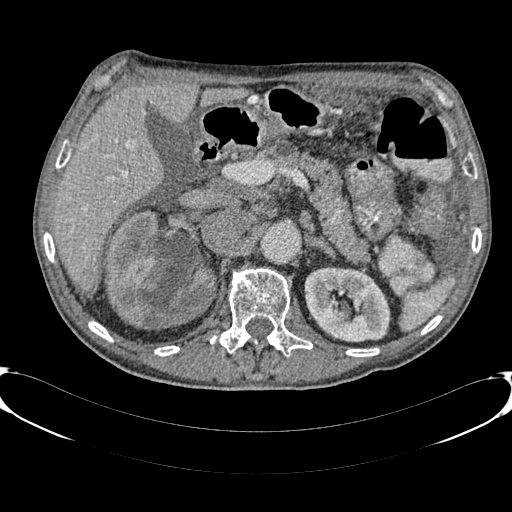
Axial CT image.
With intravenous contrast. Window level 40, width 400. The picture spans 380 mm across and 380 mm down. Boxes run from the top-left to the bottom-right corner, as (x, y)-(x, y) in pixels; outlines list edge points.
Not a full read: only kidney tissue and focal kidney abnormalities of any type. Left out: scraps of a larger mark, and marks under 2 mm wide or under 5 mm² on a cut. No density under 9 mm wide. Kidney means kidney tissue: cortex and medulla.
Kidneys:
Right kidney tissue: in two parts, outline (140, 212) (154, 213) (158, 221) (158, 231) (155, 236) (154, 242) (147, 249) (147, 254) (150, 257) (156, 257) (158, 259) (158, 267) (155, 273) (155, 287) (152, 295) (152, 301) (154, 303) (164, 304) (147, 307) (143, 316) (143, 322) (150, 328) (149, 330) (144, 330) (143, 328) (134, 328) (135, 325) (126, 321) (112, 306) (108, 297) (106, 286) (106, 270) (104, 268) (104, 256) (106, 249) (109, 245) (110, 238) (125, 220) and outline (198, 265) (206, 265) (211, 270) (214, 276) (214, 284) (215, 285) (214, 291) (212, 288) (208, 284) (203, 284) (202, 283) (192, 283) (186, 287) (183, 287) (190, 273). Left kidney tissue: (302, 266)-(391, 344).
The right kidney has a lesion of 57 x 26 mm, posteromedial part, outline (191, 283) (209, 284) (214, 291) (213, 300) (202, 314) (187, 324) (170, 329) (150, 329) (143, 323) (143, 315) (147, 306) (161, 306) (166, 304) (173, 294); mean about 35 HU.
No focal abnormality is marked in the left kidney on this image.